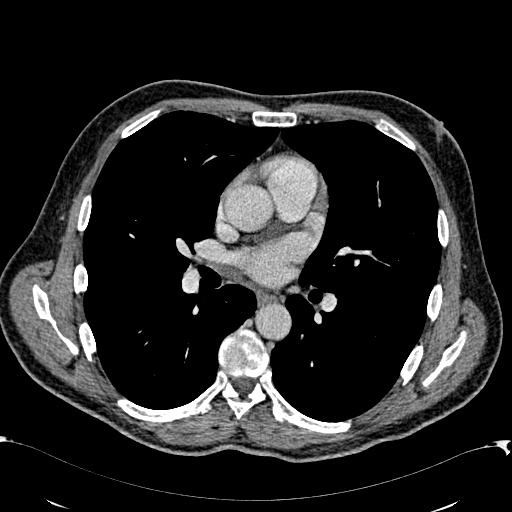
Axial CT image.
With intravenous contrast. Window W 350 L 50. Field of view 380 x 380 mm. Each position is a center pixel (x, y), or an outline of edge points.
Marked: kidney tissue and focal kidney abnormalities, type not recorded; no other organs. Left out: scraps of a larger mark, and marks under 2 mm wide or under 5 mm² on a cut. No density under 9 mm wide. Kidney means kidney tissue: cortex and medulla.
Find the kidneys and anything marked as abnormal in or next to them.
This slice is about 11 cm above the level of the kidneys and shows no kidney.